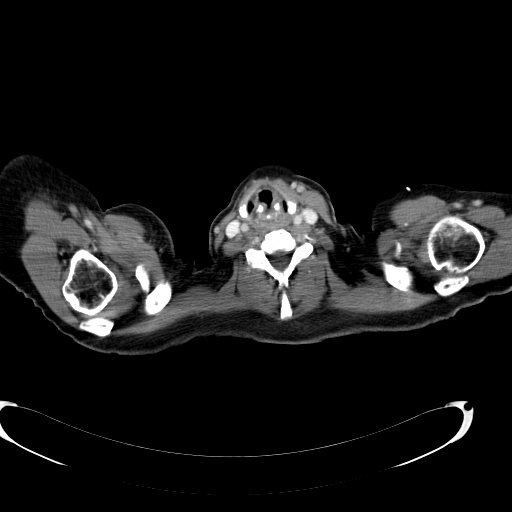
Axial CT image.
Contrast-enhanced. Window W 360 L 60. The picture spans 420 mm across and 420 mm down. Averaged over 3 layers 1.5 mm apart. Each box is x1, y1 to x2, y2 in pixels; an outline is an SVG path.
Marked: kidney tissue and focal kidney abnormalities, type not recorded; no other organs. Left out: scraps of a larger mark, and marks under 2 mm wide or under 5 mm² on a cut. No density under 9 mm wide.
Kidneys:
The slice lies above the level of the kidneys, by roughly 27 cm; no kidney tissue is cut.